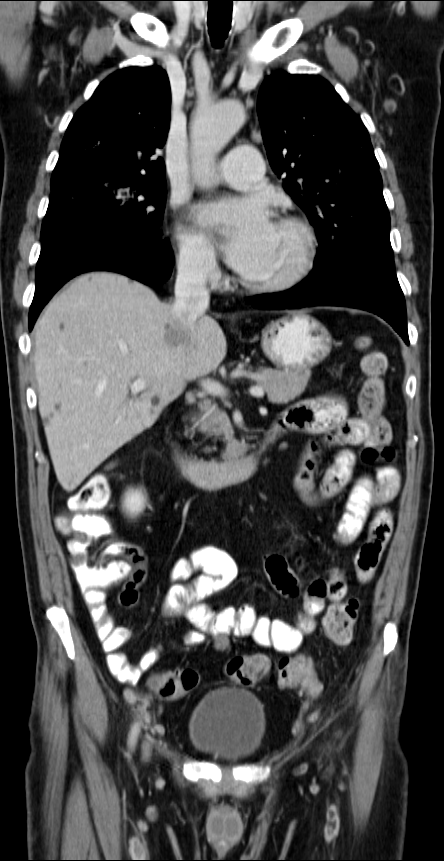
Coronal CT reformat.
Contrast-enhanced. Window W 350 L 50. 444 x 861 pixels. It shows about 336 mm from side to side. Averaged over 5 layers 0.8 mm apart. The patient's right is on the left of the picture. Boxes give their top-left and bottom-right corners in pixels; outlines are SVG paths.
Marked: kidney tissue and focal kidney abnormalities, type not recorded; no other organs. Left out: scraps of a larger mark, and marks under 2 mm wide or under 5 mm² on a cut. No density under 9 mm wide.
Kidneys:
Right kidney tissue: x1=121 y1=486 x2=147 y2=519. The left kidney is not seen on this cut.
No focal abnormality is marked in the right kidney on this image.